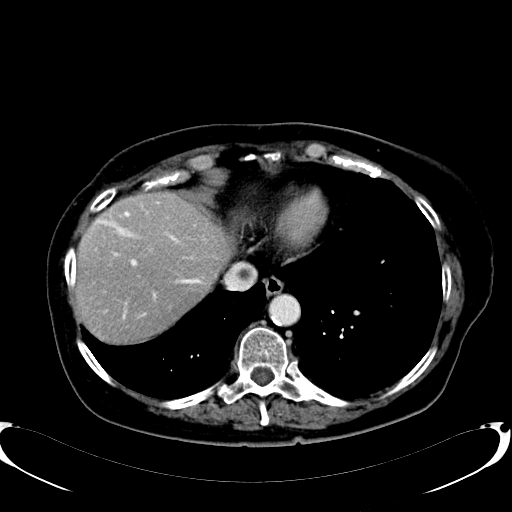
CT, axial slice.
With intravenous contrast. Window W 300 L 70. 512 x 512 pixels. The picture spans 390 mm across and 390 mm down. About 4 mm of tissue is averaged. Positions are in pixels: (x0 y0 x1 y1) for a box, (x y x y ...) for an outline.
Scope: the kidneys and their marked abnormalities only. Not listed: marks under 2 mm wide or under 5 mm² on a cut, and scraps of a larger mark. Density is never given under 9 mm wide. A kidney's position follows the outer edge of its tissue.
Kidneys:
This slice is roughly 6 cm above the level of the kidney and shows no kidney.